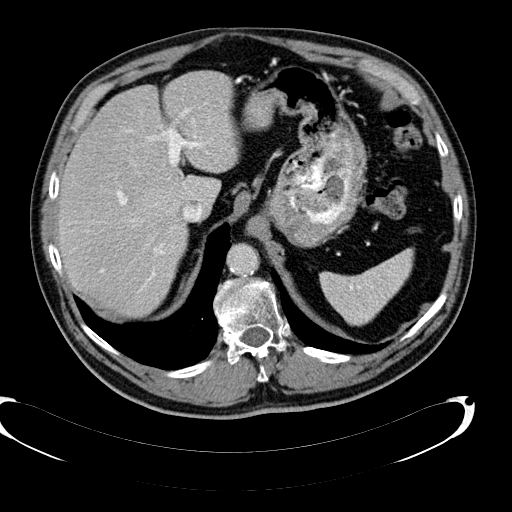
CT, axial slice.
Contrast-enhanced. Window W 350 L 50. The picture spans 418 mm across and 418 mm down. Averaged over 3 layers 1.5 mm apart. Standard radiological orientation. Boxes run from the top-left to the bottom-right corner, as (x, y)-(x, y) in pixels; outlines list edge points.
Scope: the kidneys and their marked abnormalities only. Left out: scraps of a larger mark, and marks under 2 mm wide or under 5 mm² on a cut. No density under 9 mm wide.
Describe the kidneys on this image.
The slice lies above the level of the kidneys, by about 3 cm; no kidney tissue is cut.